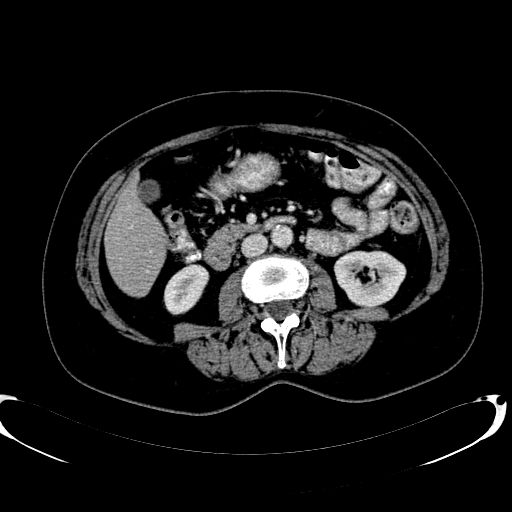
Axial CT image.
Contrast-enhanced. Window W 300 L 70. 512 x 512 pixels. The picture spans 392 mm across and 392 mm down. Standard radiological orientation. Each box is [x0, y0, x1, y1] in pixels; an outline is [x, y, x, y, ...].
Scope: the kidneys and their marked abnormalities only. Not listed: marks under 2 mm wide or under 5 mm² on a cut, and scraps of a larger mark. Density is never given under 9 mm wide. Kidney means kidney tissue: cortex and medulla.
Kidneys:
The right renal parenchyma is at [163, 263, 211, 317]; the slice crosses its lower pole. Left kidney [332, 249, 408, 309].
No focal abnormality is recorded in either kidney on this cut.